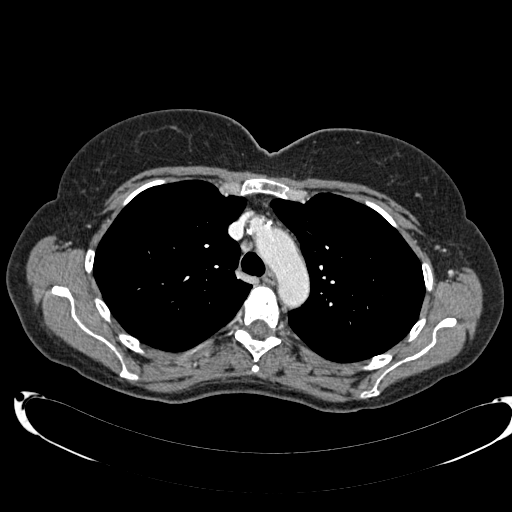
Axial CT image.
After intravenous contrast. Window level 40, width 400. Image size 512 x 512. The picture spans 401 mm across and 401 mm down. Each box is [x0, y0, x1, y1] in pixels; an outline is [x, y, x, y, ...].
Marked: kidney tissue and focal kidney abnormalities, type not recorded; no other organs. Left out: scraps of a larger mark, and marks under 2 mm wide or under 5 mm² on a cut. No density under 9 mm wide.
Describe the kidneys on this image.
The slice lies above the level of the kidneys, by about 20 cm; no kidney tissue is cut.